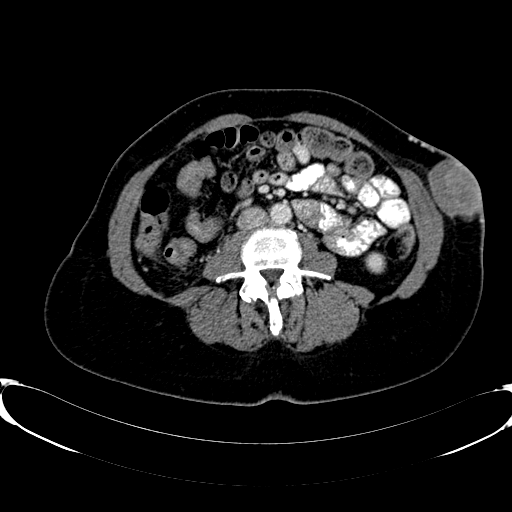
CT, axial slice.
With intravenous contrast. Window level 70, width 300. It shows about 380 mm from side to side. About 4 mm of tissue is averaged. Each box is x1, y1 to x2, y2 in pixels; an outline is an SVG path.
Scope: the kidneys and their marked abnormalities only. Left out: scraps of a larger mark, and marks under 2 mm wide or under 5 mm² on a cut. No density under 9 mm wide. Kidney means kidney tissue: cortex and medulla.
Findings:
No right kidney on this image. Left kidney x1=362 y1=250 x2=387 y2=276, cut through its lower pole.
No lesion is recorded in the left kidney on this cut.